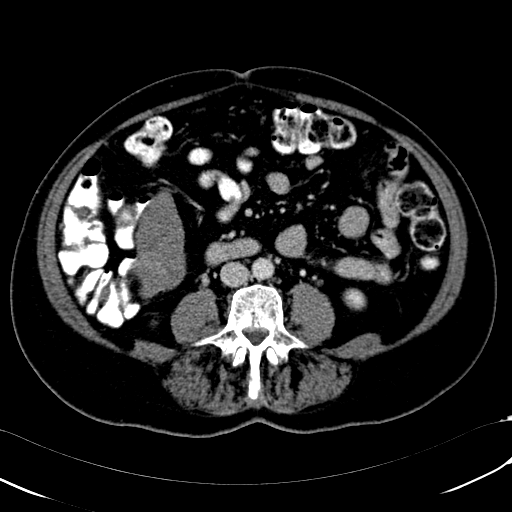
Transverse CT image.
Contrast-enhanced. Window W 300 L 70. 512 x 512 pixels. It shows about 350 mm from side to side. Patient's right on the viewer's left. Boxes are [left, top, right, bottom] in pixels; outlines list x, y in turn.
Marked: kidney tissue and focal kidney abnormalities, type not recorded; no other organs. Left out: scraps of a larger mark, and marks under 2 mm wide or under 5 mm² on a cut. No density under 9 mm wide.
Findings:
The right kidney ends at about this level. Left kidney [342, 287, 368, 311], at the level of its lower third.
The left kidney shows no marked lesion here.